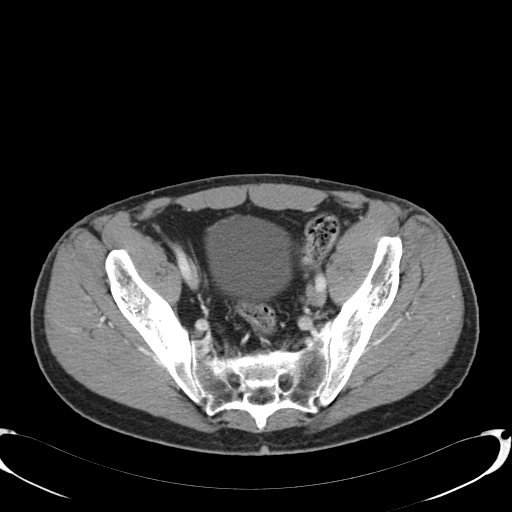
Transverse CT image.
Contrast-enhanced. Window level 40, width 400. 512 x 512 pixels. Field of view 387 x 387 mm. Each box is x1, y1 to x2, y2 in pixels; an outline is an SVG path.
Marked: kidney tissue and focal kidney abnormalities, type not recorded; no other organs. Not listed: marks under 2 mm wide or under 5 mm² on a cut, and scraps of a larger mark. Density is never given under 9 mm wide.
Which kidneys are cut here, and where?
No kidney is on this slice, which lies about 16 cm below the level of the kidney.
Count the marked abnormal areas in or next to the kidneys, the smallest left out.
None.